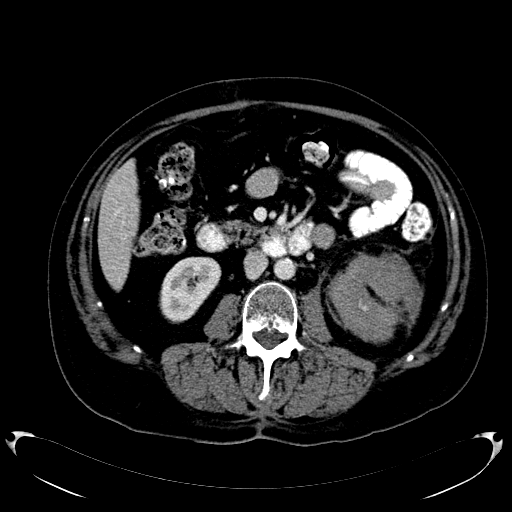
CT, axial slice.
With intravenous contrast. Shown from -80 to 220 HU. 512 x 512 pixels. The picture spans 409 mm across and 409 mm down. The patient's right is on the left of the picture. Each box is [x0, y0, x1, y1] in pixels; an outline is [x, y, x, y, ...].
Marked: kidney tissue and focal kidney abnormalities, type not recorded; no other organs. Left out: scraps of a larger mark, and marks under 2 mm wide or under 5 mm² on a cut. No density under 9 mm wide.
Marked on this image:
Right kidney tissue: [158, 255, 224, 325], cut through its lower pole. No left kidney tissue is outlined on this cut, only the abnormality.
73 by 72 mm abnormality of the left kidney, outline [384, 252, 396, 254, 406, 262, 415, 275, 417, 281, 418, 278, 421, 299, 418, 313, 413, 321, 408, 318, 399, 320, 395, 324, 391, 336, 387, 340, 370, 341, 358, 336, 352, 330, 344, 325, 330, 301, 330, 286, 332, 281, 335, 280, 345, 270, 351, 260, 356, 255, 370, 254, 378, 257]; attenuation near 55 HU.
No focal abnormality is marked in the right kidney on this image.